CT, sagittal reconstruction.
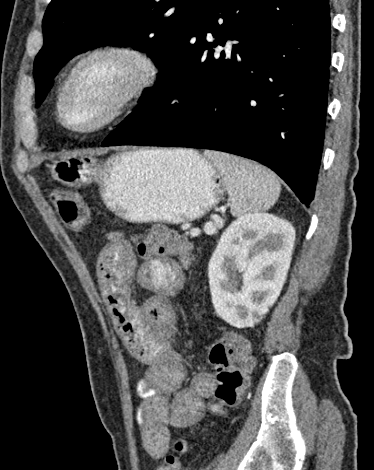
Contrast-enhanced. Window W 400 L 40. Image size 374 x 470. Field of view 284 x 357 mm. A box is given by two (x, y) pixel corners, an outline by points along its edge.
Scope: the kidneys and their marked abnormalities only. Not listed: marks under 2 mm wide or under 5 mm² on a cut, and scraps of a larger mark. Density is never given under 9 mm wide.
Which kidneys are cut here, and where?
Left kidney tissue: (207, 211)-(297, 330).
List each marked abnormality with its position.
Left renal focal lesion, at (259, 300)-(267, 305); seen only at its margin on this cut.